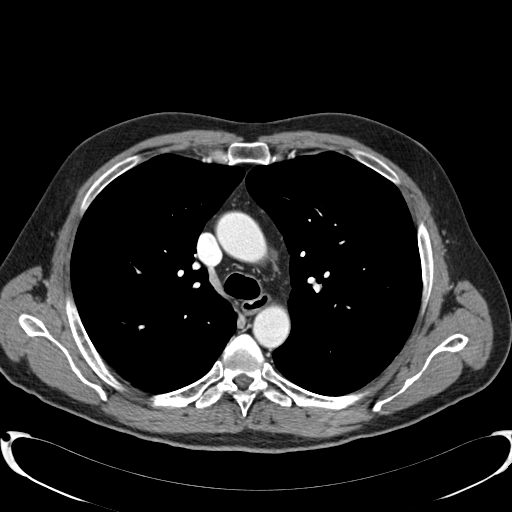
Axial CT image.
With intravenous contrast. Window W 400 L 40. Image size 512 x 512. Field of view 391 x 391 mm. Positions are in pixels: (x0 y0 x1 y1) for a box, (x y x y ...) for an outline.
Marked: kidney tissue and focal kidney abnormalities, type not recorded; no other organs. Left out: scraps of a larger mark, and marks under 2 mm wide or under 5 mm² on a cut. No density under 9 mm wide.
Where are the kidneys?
No kidney is on this slice, which lies about 21 cm above the level of the kidney.
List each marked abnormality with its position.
None.